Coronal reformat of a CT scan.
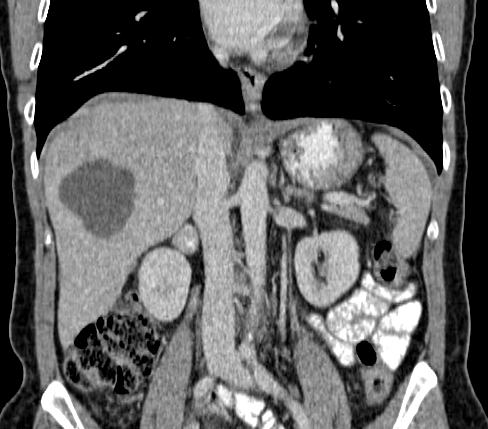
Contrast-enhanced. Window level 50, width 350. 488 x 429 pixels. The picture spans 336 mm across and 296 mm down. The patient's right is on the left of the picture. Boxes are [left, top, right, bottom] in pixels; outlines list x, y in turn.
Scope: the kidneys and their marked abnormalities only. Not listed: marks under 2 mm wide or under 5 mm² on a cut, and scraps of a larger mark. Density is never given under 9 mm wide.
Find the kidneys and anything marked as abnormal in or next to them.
Right kidney [137, 244, 193, 324]. Left kidney [292, 229, 362, 309].
No focal abnormality is marked in either kidney on this image.